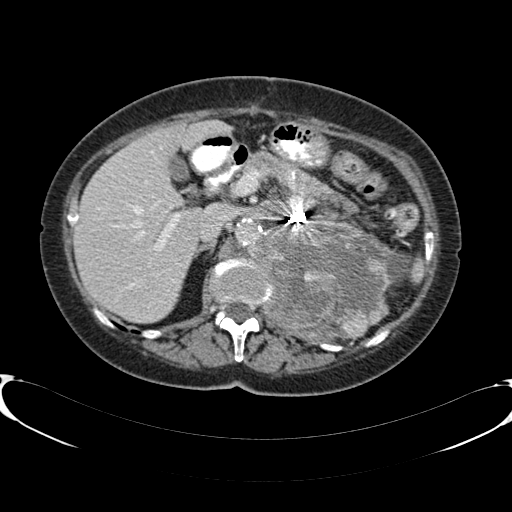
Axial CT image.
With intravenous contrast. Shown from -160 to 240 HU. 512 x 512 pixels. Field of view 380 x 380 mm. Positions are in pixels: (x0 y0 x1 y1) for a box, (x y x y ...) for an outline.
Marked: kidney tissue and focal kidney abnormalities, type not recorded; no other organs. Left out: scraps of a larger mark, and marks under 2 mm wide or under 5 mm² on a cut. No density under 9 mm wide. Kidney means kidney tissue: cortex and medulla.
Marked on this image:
This slice is less than 3 cm above the level of the kidney and shows no kidney.